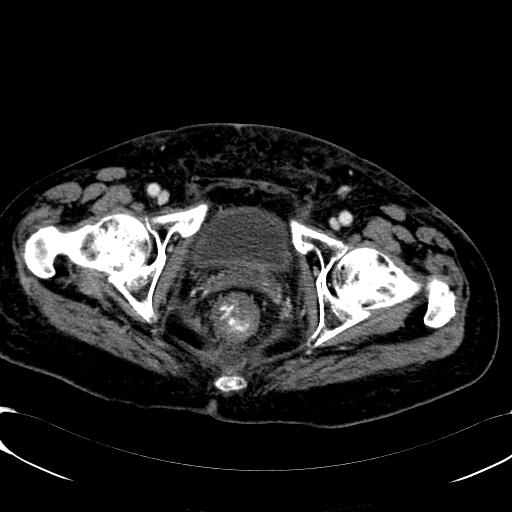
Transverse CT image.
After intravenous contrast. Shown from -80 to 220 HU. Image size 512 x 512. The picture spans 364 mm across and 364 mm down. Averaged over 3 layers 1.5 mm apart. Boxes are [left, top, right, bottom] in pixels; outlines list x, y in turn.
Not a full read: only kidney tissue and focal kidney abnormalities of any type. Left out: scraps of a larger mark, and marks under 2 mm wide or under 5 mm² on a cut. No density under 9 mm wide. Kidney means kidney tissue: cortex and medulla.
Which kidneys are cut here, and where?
The slice lies below the level of the kidneys, by roughly 16 cm; no kidney tissue is cut.
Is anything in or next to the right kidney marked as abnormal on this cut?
No.
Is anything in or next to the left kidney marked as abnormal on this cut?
No.